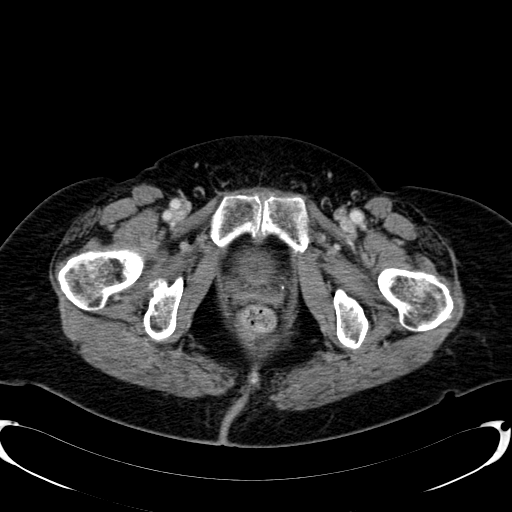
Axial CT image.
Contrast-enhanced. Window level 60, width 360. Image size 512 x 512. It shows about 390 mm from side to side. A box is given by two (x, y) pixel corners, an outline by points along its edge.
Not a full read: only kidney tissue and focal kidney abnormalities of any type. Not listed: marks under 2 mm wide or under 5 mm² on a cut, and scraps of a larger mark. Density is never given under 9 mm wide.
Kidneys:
The slice lies below the level of the kidney, by about 19 cm; no kidney tissue is cut.